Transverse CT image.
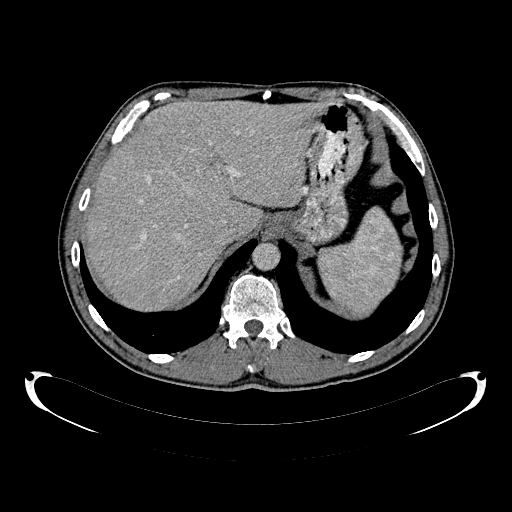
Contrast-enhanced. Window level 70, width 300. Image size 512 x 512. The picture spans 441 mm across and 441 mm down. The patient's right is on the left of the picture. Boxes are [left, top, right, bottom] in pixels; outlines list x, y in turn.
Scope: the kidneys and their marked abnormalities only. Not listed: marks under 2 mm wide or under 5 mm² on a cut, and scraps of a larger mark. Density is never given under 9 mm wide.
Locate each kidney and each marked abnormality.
No kidney is on this slice, which lies roughly 3 cm above the level of the kidneys.